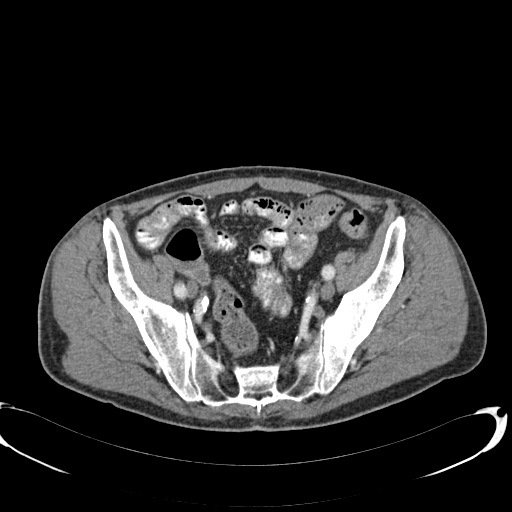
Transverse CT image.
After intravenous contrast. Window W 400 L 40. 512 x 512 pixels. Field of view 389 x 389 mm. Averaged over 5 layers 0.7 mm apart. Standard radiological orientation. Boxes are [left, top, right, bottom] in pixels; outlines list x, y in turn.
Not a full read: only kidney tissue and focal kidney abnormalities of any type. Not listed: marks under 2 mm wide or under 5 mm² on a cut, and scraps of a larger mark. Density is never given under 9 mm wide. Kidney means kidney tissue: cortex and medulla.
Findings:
The slice lies below the level of the kidney, by about 11 cm; no kidney tissue is cut.